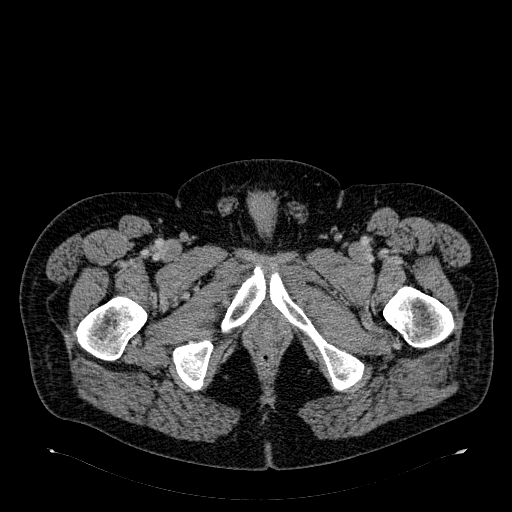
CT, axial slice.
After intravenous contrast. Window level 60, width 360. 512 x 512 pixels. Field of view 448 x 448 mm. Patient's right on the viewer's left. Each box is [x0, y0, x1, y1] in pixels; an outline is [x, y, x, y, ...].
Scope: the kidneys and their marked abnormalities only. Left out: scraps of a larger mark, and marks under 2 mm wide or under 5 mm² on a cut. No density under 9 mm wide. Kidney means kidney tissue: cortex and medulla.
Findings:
The slice lies below the level of the kidneys, by about 26 cm; no kidney tissue is cut.